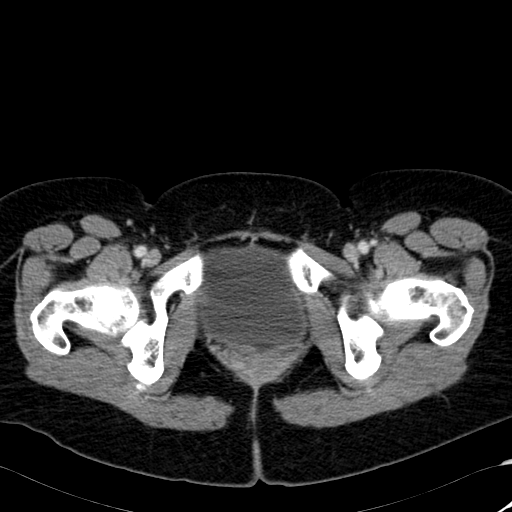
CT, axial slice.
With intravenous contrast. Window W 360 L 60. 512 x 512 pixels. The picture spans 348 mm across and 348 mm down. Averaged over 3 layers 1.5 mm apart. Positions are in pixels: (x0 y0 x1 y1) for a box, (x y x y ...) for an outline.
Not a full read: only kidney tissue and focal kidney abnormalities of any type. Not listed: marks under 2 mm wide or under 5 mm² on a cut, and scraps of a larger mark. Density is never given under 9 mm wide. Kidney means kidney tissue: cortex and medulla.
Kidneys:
No kidney is on this slice, which lies about 15 cm below the level of the kidneys.